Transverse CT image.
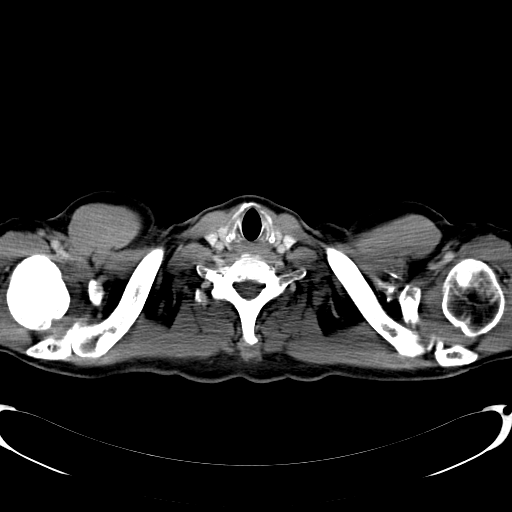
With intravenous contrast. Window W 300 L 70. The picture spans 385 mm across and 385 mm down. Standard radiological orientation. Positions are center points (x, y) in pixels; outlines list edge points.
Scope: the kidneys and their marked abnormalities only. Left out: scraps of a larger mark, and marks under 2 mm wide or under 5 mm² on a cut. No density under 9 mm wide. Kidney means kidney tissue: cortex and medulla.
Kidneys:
No kidney is on this slice, which lies about 33 cm above the level of the kidneys.